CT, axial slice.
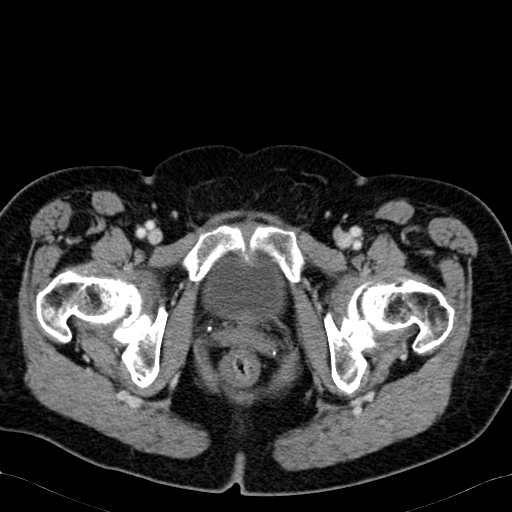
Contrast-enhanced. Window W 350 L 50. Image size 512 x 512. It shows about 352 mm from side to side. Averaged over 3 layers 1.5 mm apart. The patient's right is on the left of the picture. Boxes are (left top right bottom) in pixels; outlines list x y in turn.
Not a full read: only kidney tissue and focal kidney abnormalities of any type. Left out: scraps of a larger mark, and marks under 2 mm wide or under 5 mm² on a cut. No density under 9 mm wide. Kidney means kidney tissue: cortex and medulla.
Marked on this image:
No kidney is on this slice, which lies about 18 cm below the level of the kidney.